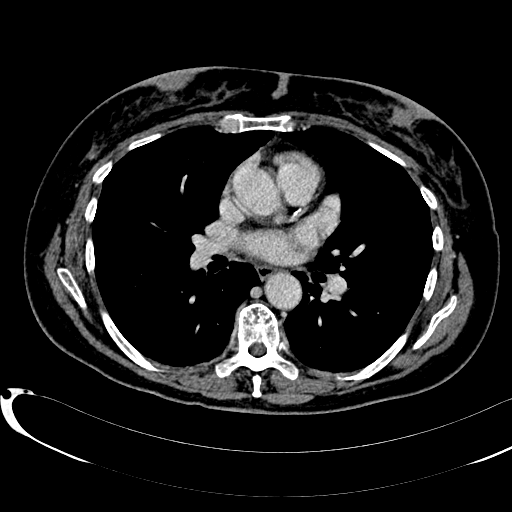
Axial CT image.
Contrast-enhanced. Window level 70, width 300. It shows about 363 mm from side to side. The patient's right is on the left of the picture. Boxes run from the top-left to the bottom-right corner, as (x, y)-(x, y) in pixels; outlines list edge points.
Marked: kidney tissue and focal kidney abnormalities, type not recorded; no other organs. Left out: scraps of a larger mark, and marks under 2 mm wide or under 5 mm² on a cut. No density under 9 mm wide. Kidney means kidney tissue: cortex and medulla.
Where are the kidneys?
The slice lies above the level of the kidneys, by roughly 13 cm; no kidney tissue is cut.
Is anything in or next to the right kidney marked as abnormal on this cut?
No.
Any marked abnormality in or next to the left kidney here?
No.